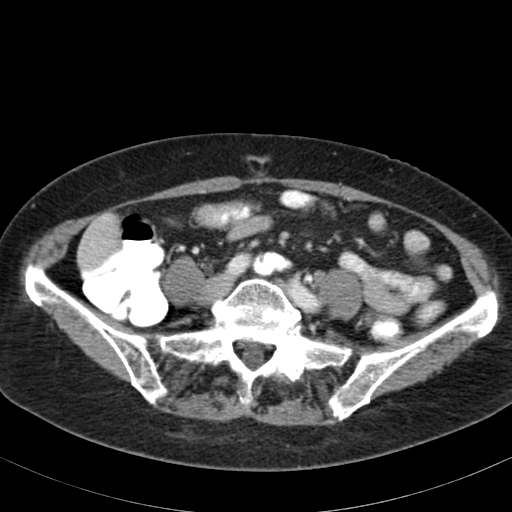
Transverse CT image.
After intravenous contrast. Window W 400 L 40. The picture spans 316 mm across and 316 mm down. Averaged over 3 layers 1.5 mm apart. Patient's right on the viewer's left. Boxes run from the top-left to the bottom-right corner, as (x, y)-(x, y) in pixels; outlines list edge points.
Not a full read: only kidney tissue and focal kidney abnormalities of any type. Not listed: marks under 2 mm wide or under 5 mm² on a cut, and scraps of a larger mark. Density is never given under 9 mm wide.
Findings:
No kidney is on this slice, which lies about 6 cm below the level of the kidneys.